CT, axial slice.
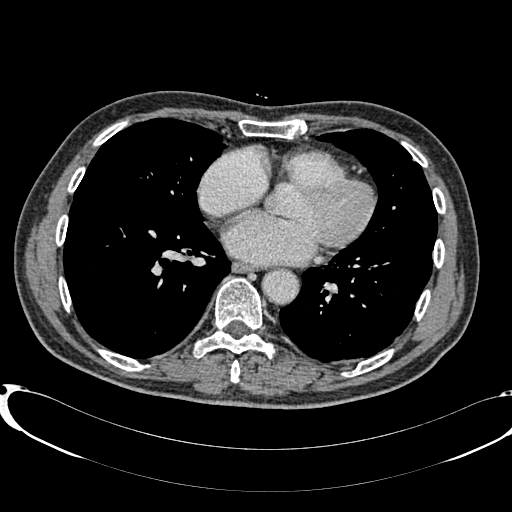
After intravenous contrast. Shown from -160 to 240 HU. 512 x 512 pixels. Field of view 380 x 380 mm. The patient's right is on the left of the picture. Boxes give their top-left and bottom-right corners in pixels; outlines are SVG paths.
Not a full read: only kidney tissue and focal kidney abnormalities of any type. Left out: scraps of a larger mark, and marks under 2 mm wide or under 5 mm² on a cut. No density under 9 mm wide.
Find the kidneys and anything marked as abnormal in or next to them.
This slice is about 14 cm above the level of the kidney and shows no kidney.